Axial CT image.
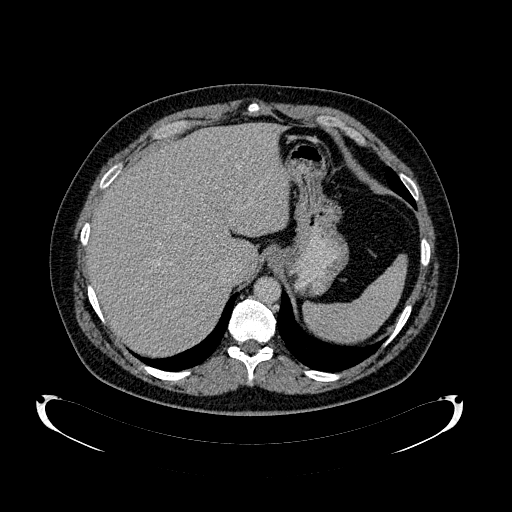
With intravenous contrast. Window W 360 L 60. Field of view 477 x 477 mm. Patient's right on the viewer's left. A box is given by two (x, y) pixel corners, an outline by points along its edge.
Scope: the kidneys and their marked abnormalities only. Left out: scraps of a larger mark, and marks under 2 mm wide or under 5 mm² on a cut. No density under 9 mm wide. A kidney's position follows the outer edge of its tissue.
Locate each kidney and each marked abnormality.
The slice lies above the level of the kidneys, by about 4 cm; no kidney tissue is cut.